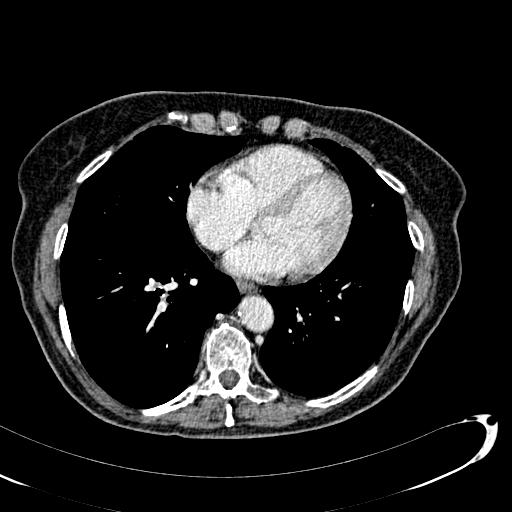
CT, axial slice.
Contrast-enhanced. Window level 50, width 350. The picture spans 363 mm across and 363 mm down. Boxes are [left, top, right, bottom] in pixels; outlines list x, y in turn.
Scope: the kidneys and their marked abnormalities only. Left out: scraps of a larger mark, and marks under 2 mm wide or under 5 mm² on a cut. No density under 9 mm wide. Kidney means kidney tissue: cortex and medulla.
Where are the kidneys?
No kidney is on this slice, which lies roughly 9 cm above the level of the kidneys.
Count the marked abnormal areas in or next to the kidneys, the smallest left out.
None.